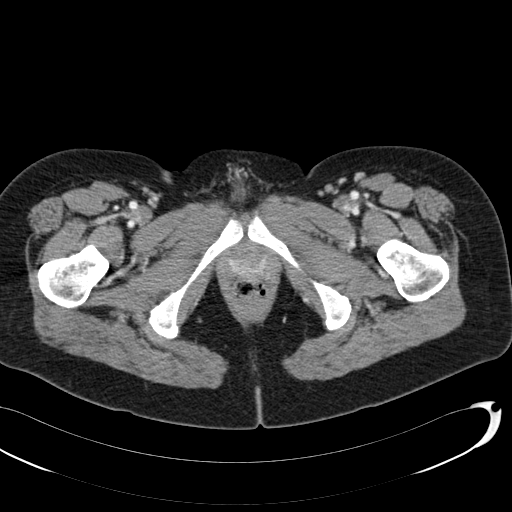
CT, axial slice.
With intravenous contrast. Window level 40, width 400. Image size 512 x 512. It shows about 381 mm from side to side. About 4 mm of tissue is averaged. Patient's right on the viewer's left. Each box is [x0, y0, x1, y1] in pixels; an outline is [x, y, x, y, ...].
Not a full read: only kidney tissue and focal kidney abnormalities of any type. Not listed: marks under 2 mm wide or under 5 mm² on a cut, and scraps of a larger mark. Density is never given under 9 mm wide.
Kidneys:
This slice is roughly 19 cm below the level of the kidneys and shows no kidney.